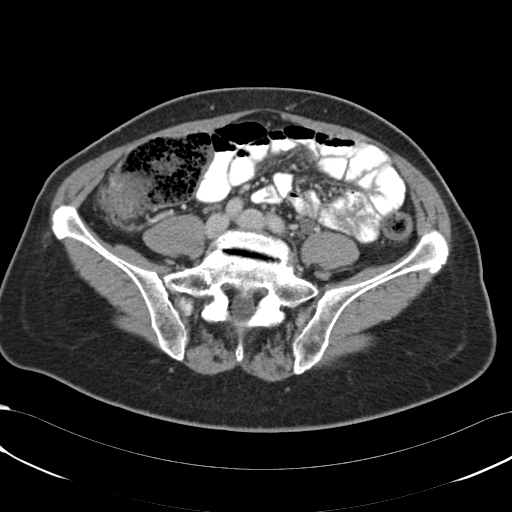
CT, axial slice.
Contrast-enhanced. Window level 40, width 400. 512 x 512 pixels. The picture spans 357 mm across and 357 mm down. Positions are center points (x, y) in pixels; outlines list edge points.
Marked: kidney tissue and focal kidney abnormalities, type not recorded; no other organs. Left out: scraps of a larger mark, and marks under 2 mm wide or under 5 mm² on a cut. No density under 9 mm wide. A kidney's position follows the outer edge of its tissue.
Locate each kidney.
No kidney is on this slice, which lies less than 3 cm below the level of the kidneys.
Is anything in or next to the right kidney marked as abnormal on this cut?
No.
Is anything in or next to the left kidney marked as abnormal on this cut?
No.